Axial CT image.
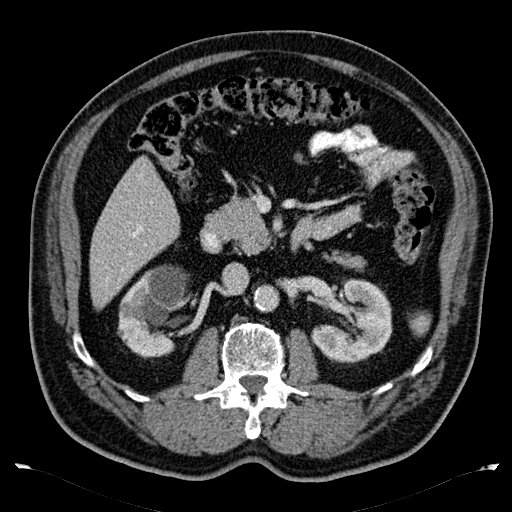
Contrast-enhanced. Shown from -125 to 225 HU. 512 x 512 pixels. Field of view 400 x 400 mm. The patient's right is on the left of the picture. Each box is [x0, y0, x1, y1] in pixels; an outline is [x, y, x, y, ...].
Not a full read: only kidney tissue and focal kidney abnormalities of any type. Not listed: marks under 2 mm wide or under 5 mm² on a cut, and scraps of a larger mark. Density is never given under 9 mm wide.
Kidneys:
Right kidney tissue: outline [146, 271, 149, 271, 147, 283, 150, 295, 147, 295, 145, 297, 144, 314, 148, 321, 144, 319, 141, 322, 140, 325, 147, 328, 152, 334, 165, 335, 174, 344, 174, 349, 169, 354, 160, 357, 157, 357, 158, 355, 157, 353, 155, 357, 144, 357, 135, 353, 128, 346, 128, 340, 126, 338, 122, 338, 125, 334, 122, 330, 119, 329, 121, 303, 125, 295], at the level of its mid portion. Left kidney [310, 278, 394, 364]; the slice crosses its mid portion.
The right kidney has an abnormality of 6 x 6 mm, lateral part, at [116, 329, 126, 338]. Abnormality of the right kidney, at [122, 337, 129, 345]; under 5 mm on this cut. 50 x 32 mm abnormality of the right kidney, anteromedial part, outline [163, 264, 172, 264, 184, 270, 187, 277, 187, 289, 181, 301, 176, 306, 166, 307, 169, 311, 169, 317, 164, 325, 155, 326, 151, 324, 144, 315, 145, 296, 150, 295, 151, 297, 152, 295, 148, 289, 147, 277, 150, 270, 156, 266]; attenuation near 10 HU, close to water in density. Abnormality of the left kidney, at [316, 327, 323, 332]; smaller than 5 mm in this plane. Abnormality of the left kidney, at [350, 353, 358, 359]; under 5 mm on this cut.